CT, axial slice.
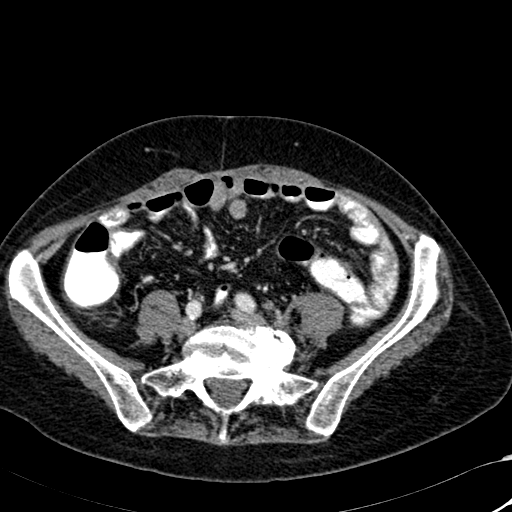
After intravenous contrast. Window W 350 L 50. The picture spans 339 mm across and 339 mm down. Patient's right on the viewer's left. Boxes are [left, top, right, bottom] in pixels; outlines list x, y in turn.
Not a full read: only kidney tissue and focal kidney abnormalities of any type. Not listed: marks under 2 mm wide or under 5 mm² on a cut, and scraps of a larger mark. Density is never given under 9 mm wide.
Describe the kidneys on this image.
No kidney is on this slice, which lies roughly 6 cm below the level of the kidney.